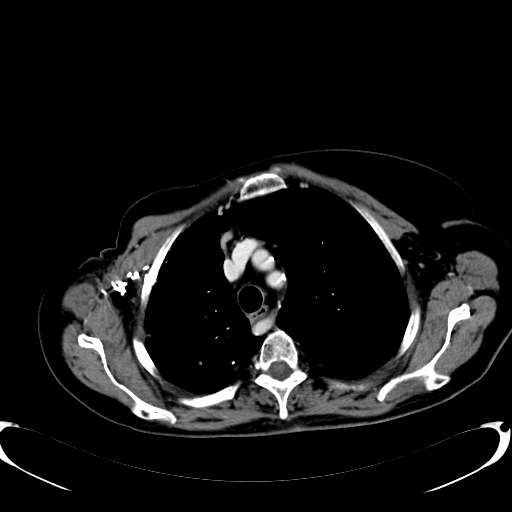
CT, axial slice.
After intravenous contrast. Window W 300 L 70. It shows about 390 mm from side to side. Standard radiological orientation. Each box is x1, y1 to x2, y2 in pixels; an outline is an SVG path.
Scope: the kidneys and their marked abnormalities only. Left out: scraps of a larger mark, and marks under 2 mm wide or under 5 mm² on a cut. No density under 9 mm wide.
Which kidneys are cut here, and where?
No kidney is on this slice, which lies about 22 cm above the level of the kidney.
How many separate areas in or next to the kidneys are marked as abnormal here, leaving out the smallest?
None.